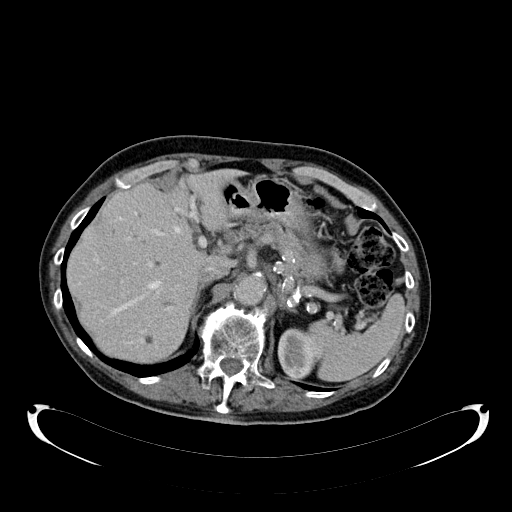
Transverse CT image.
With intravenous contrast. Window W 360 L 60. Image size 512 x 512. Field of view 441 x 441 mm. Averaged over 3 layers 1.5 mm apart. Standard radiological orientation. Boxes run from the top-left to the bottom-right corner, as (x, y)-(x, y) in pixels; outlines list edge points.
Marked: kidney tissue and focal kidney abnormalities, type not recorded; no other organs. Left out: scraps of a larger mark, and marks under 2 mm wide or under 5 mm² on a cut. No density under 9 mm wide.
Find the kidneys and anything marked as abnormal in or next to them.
No right kidney on this image. Left kidney tissue: outline (291, 329) (300, 330) (307, 334) (309, 341) (314, 349) (316, 361) (310, 373) (303, 378) (299, 378) (298, 380) (294, 380) (293, 378) (284, 373) (279, 361) (279, 356) (277, 355) (277, 347) (279, 346) (279, 341) (282, 334), cut through its upper pole.
The left kidney shows no marked focal abnormality here.